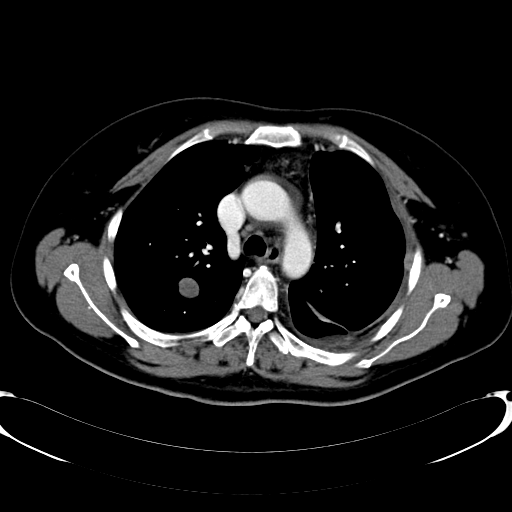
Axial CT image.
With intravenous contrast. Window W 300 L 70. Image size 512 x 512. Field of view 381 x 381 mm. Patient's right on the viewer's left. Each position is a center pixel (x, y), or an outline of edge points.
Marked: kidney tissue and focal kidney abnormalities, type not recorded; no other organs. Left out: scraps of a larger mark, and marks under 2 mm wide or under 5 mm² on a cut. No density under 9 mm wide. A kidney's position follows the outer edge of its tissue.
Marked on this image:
No kidney is on this slice, which lies about 14 cm above the level of the kidneys.